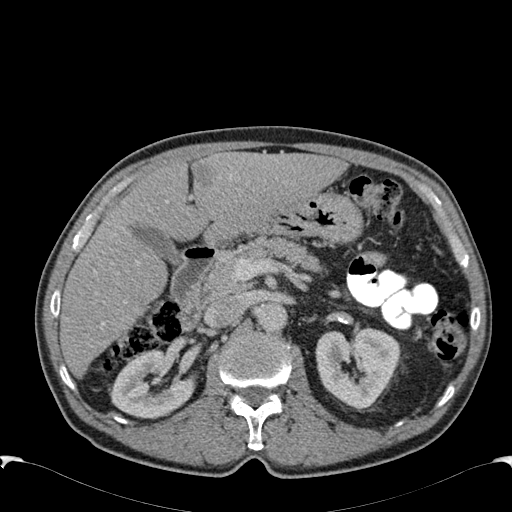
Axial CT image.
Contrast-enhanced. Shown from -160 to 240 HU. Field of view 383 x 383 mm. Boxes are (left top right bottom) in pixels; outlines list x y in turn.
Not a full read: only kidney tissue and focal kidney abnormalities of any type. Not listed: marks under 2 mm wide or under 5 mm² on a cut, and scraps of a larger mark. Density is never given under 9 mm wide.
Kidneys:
Right kidney tissue: outline (153 351 163 352 162 354 168 360 168 364 166 368 156 376 153 373 151 373 145 378 145 380 149 384 149 388 152 392 155 393 161 391 165 388 170 387 175 382 183 381 186 378 193 379 196 383 196 387 189 400 169 414 163 415 159 418 135 417 132 414 128 414 119 409 113 403 111 396 114 381 119 373 131 362), at the level of its mid portion. Left kidney tissue: outline (364 329 374 329 390 335 397 341 399 354 395 369 384 390 371 404 371 406 358 409 339 399 323 386 319 374 319 367 316 361 316 347 318 344 318 339 323 337 321 336 322 334 328 333 329 331 338 331 343 334 345 339 348 342 349 341 350 355 347 361 341 363 341 371 350 380 358 382 361 379 361 377 365 374 365 370 361 361 361 357 356 352 355 339).
No abnormality is recorded in either kidney on this cut.